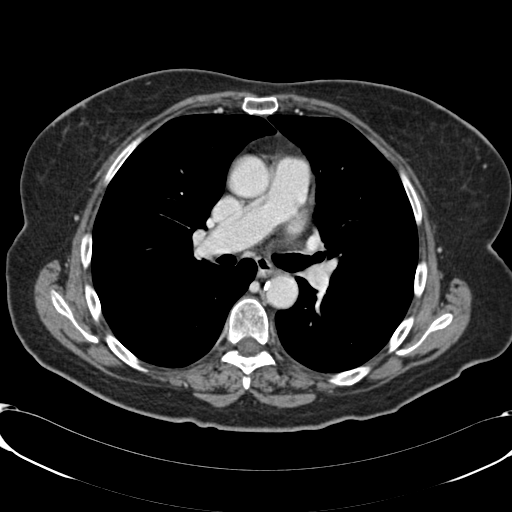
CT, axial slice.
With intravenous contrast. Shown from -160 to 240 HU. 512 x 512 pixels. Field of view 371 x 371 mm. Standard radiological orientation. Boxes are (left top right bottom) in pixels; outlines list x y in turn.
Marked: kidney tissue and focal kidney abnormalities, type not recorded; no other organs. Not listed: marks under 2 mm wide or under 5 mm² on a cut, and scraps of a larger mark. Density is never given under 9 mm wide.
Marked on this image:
This slice is about 12 cm above the level of the kidneys and shows no kidney.